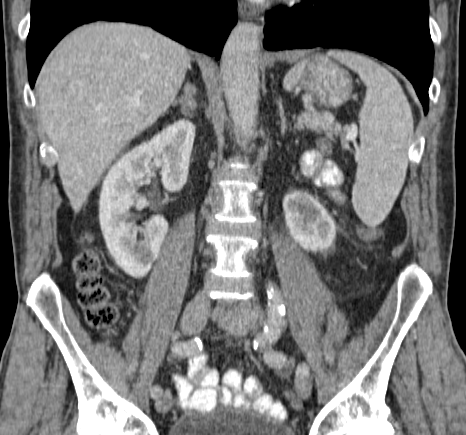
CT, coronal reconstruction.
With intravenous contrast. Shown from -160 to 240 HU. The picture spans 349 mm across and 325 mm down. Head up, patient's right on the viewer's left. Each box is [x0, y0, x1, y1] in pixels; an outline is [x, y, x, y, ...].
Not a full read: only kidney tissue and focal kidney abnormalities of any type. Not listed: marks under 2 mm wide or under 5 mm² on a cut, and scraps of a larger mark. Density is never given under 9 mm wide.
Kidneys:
Right kidney tissue: outline [180, 120, 186, 120, 194, 126, 193, 150, 191, 152, 189, 174, 187, 176, 185, 184, 178, 192, 174, 193, 167, 190, 163, 184, 162, 168, 159, 166, 154, 166, 151, 168, 150, 174, 143, 180, 142, 186, 139, 188, 139, 196, 134, 206, 131, 208, 130, 219, 134, 221, 134, 225, 136, 227, 136, 239, 138, 241, 144, 237, 143, 231, 150, 219, 154, 217, 162, 217, 166, 219, 169, 226, 164, 236, 159, 255, 155, 258, 150, 249, 146, 249, 141, 254, 141, 261, 143, 264, 146, 265, 152, 263, 147, 275, 142, 279, 133, 279, 129, 275, 127, 275, 126, 272, 121, 269, 111, 257, 107, 247, 106, 240, 103, 235, 102, 228, 100, 226, 100, 195, 102, 193, 103, 182, 108, 171, 120, 158, 122, 158, 131, 150, 133, 150, 136, 146, 139, 146, 147, 140, 150, 140, 156, 134, 165, 130, 168, 126]. Left kidney [281, 188, 338, 257].
13 x 10 mm focal abnormality of the right kidney, medial lower pole, at [140, 248, 156, 266]; about 50 HU inside, darker than the nearby kidney tissue (about 130 HU).
No focal abnormality is recorded in the left kidney on this cut.